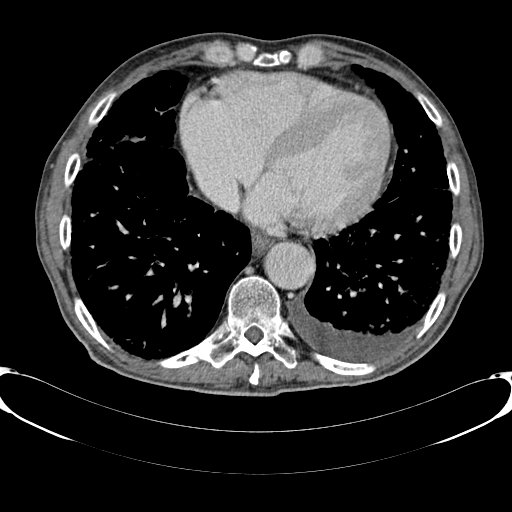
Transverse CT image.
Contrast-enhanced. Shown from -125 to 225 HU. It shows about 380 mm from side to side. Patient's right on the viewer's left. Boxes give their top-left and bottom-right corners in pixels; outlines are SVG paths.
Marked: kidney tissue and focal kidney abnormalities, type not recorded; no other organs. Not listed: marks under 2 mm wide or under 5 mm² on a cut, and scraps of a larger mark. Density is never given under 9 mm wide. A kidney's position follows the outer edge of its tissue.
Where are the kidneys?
The slice lies above the level of the kidneys, by roughly 6 cm; no kidney tissue is cut.
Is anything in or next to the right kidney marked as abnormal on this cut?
No.
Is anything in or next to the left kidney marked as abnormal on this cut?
No.